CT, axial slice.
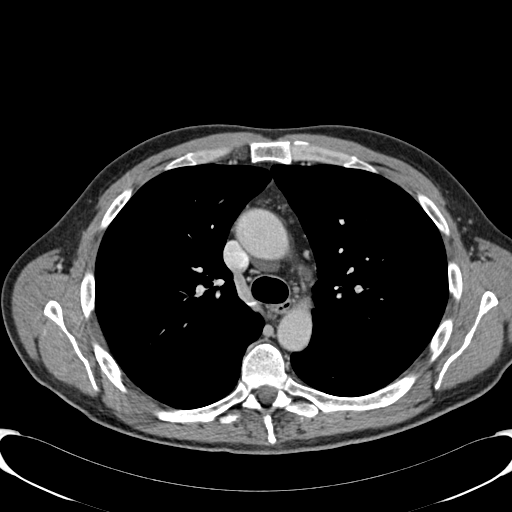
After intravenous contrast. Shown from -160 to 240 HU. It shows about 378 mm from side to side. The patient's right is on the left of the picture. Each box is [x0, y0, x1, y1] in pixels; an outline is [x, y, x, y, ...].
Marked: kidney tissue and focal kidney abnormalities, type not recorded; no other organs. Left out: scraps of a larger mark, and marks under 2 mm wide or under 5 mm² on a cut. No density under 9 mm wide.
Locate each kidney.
This slice is roughly 19 cm above the level of the kidney and shows no kidney.
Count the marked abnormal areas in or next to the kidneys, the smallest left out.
None.